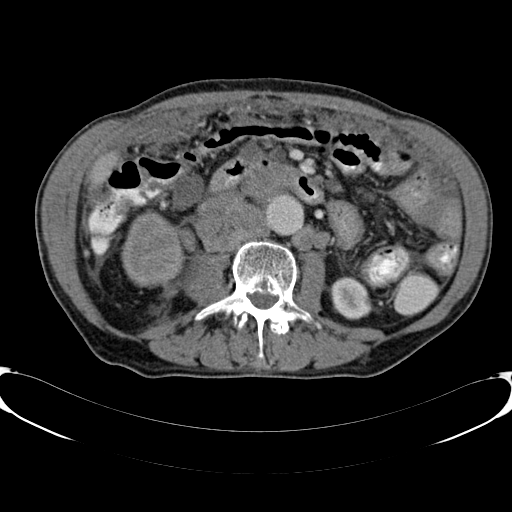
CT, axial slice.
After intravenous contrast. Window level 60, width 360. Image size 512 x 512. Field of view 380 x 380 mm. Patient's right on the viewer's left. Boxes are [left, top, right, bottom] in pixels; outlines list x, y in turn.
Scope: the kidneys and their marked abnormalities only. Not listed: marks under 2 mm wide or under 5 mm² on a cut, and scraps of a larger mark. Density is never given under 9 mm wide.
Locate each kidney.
Right kidney tissue: outline [146, 212, 154, 212, 160, 214, 167, 221, 167, 223, 173, 230, 175, 236, 177, 237, 179, 244, 181, 245, 183, 255, 185, 256, 185, 263, 183, 264, 182, 272, 177, 279, 167, 279, 156, 284, 137, 283, 131, 279, 131, 277, 128, 275, 127, 270, 125, 269, 123, 248, 125, 241, 127, 240, 129, 229, 131, 228, 132, 222, 136, 219, 136, 217, 139, 216, 141, 213]. Left kidney tissue: outline [345, 276, 358, 280, 368, 290, 369, 298, 366, 299, 364, 302, 366, 304, 369, 303, 370, 305, 371, 303, 372, 311, 365, 317, 360, 319, 349, 319, 344, 317, 334, 309, 333, 300, 331, 299, 331, 287, 333, 286, 335, 280, 344, 278], cut through its lower pole.
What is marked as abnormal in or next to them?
Left renal abnormality, at [363, 298, 370, 305]; smaller than 5 mm in this plane.
No focal abnormality is marked in the right kidney on this image.